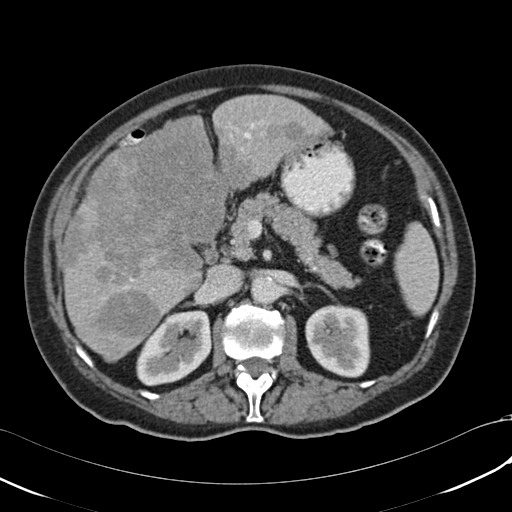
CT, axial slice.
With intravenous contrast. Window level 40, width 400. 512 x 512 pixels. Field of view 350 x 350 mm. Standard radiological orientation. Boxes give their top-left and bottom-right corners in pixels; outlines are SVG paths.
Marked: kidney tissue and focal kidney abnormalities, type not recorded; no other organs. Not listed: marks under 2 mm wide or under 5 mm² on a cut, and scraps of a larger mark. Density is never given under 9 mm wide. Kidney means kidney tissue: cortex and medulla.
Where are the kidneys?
Right kidney tissue: outline M189 311H203L208 317L210 322L212 340V350L209 355L198 367L182 379L168 384H160L159 386L149 387L144 385L138 378L136 365L146 341L160 326L165 318L172 314Z. Left kidney tissue: outline M329 306H341L349 309L358 310L365 315L367 320L371 356L364 372L358 377L340 376L342 375L324 367L313 357L311 349L308 346L305 327L307 320L325 307Z; the slice crosses its upper pole.
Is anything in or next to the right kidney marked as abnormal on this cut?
No. No focal abnormality is marked in the right kidney on this image.
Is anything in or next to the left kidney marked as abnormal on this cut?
No. No focal abnormality is marked in the left kidney on this image.